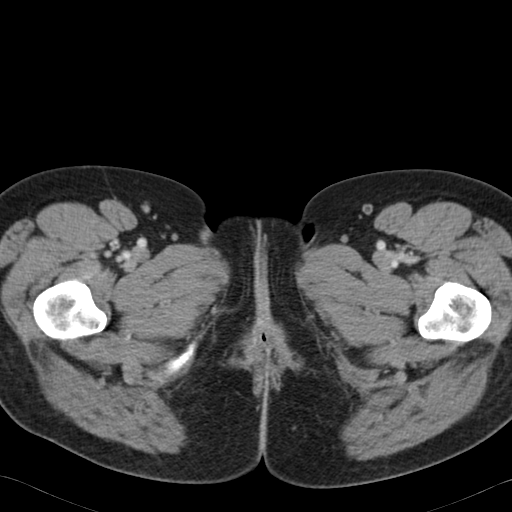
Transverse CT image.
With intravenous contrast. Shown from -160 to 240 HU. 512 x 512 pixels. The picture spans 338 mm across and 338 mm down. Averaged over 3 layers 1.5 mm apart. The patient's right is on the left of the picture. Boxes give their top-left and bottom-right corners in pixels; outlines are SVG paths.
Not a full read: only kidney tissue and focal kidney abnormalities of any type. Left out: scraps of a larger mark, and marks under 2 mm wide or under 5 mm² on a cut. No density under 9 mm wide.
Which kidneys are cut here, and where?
The slice lies below the level of the kidneys, by roughly 23 cm; no kidney tissue is cut.
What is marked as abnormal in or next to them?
None.